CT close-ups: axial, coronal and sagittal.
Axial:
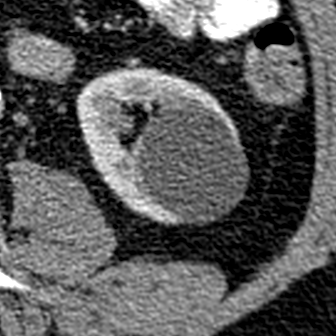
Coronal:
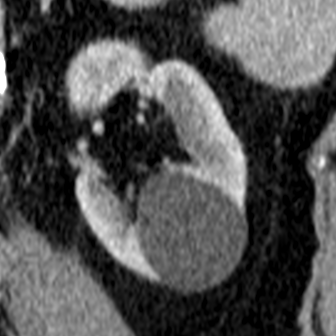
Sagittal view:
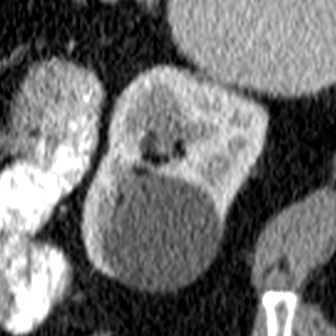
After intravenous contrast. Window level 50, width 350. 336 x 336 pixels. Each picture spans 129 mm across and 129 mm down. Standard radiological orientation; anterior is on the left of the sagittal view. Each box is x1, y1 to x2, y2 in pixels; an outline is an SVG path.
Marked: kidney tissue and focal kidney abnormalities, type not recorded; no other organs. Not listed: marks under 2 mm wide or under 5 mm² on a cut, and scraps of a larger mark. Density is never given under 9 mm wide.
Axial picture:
Left kidney tissue: outline M123 70H154L198 87L201 90L208 92L221 105L224 113L231 120L232 125L228 126L220 117L207 107H200L198 105L179 107L171 112L158 115L155 118L151 117L154 111L150 107H138L136 109H132L125 118V130L127 132H130L142 126L143 127L142 133L135 143V146L137 148V175L140 183L147 192V195L170 213L187 219V223H162L156 219H150L137 213L105 181L104 177L97 170L90 158V154L83 137L82 128L80 126V109L78 107V100L83 90L91 82L110 73L121 72Z, cut through its lower pole.
Abnormality of the left kidney, posterolateral part, 4.6 x 4.2 cm, outline M187 105L208 107L221 117L229 126L246 160V185L241 198L228 211L210 221H190L169 213L153 199L147 196V193L140 184L137 176V149L135 147V142L142 130L157 115L170 112L178 107H185Z; average density 10 HU, near water density.
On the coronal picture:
Left kidney tissue: in two parts, outline M101 41H119L133 46L142 58L146 68H151L160 61H169L176 59L179 61H185L199 71L218 100L219 106L230 129L244 150L247 168L245 212L237 207L233 199L212 183L204 182L201 179L184 174L181 171H165L162 174H157V170L162 167L165 168L175 164L187 163L190 161L191 157L184 137L177 130L172 118L166 113L150 92L149 78L147 76L138 77L131 81L101 108H75L73 106L68 92V77L73 62L86 47Z and outline M84 168L92 169L102 178L110 192L126 213L137 216V243L144 253L147 263L157 278V283L121 264L87 225L76 194L77 177L79 172Z.
4.9 x 4.2 cm abnormality of the left kidney, lateral lower pole, outline M164 171H183L188 175H193L198 179H203L206 182L213 183L235 200L236 204L246 218V245L236 267L228 276L213 288L204 292H173L165 285L160 284L147 264L145 257L137 244V205L140 192L143 185L151 175H158Z.
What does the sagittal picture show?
Left kidney tissue: outline M157 66H171L196 78L201 84L210 89L218 92L230 93L235 96H241L245 99L255 102L263 109L267 120L263 152L257 164L242 184L226 216V219L223 220L219 215L215 201L193 184L176 178L173 175L150 174L152 167L157 162L162 161L165 157L158 155L150 147L147 148L145 150L144 162L139 171L141 178L130 186L124 202L112 216L109 226L100 244L109 270L107 273L95 267L86 247L84 233L85 204L93 179L106 153L109 127L119 101L135 78L141 75L145 70Z.
Abnormality of the left kidney, lower pole, 4.8 x 4.4 cm, outline M147 175H174L187 182L193 183L215 200L222 218L220 237L216 252L211 260V264L195 280L175 292H140L137 289L123 284L108 269L100 243L109 224L110 218L125 199L130 184Z.
Axial x1=133 y1=103 x2=248 y2=223, coronal x1=135 y1=169 x2=248 y2=294 and sagittal x1=98 y1=173 x2=224 y2=294 show the same abnormality: left kidney, posterolateral lower pole, 42 x 47 x 46 mm (transverse x AP x craniocaudal).